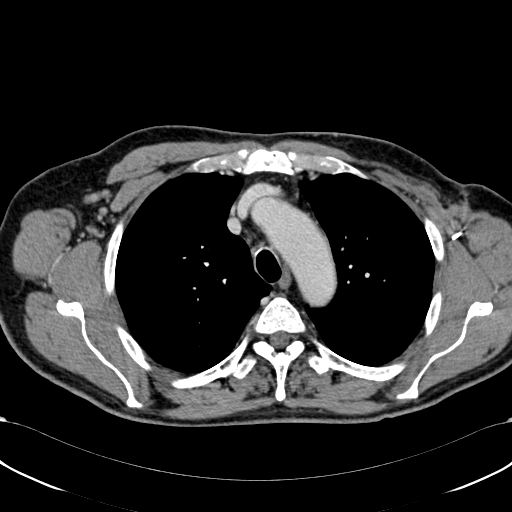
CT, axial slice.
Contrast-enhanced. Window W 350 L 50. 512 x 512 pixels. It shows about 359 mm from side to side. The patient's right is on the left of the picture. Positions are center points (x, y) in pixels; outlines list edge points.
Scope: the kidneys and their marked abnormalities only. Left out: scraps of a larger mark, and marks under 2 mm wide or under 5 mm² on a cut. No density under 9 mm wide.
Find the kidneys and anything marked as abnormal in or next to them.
No kidney is on this slice, which lies about 22 cm above the level of the kidneys.